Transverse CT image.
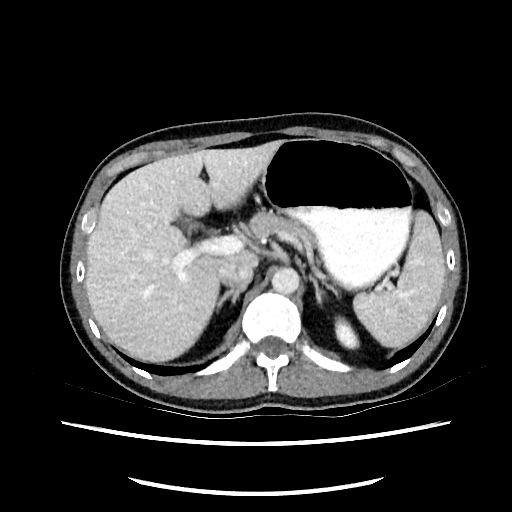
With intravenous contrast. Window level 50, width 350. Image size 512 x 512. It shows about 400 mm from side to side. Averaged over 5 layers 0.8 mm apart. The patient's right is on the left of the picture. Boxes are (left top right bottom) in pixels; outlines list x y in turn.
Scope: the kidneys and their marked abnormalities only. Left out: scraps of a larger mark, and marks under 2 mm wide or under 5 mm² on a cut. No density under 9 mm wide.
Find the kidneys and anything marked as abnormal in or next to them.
No right kidney on this image. Left kidney tissue: (333 315 361 352), cut through its upper pole.
No lesion is recorded in the left kidney on this cut.